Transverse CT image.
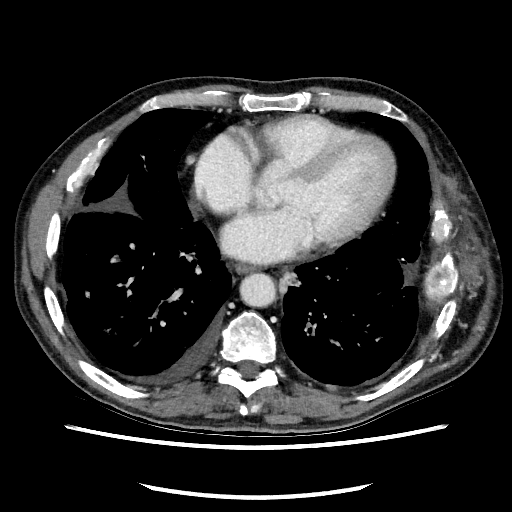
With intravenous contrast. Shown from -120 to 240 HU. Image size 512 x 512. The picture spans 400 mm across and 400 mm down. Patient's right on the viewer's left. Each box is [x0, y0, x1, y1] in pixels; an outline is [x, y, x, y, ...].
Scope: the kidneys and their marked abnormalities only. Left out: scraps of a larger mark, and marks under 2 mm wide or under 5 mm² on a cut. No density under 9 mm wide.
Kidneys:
This slice is about 7 cm above the level of the kidneys and shows no kidney.